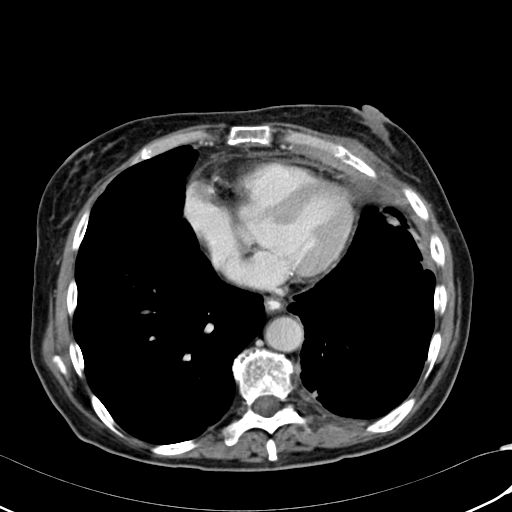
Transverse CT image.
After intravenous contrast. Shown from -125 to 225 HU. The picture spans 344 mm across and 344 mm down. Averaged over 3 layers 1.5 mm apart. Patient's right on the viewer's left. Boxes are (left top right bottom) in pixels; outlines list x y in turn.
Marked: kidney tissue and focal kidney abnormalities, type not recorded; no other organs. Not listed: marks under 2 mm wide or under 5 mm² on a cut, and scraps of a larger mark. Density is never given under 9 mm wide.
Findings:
This slice is roughly 8 cm above the level of the kidneys and shows no kidney.